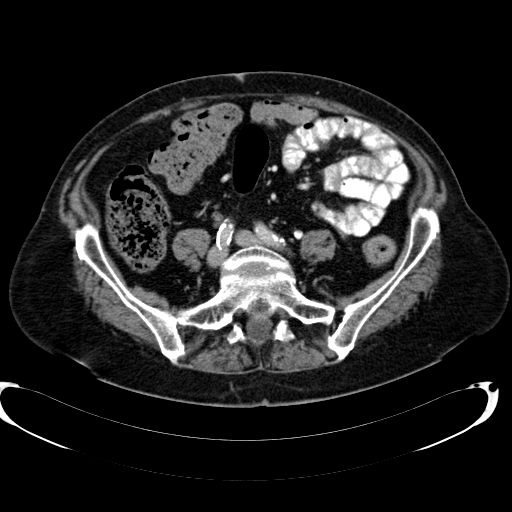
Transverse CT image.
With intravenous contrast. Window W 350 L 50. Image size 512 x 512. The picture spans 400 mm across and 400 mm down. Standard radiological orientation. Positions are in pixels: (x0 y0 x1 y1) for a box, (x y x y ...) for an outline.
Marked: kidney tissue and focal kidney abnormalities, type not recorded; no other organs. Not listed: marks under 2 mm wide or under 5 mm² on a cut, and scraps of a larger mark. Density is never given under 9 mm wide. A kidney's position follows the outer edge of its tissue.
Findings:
This slice is less than 3 cm below the level of the kidneys and shows no kidney.